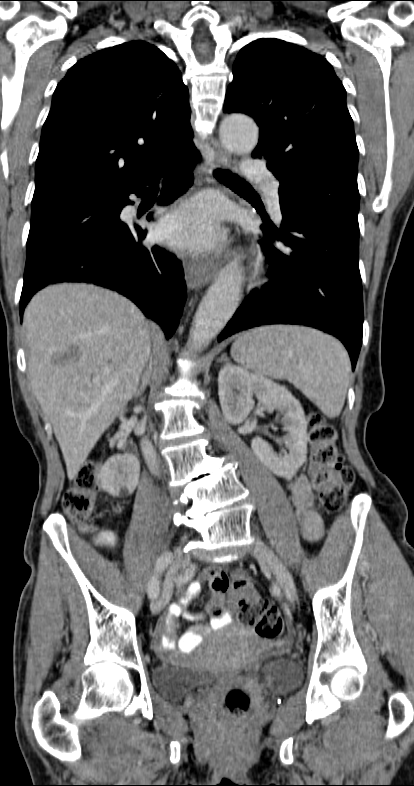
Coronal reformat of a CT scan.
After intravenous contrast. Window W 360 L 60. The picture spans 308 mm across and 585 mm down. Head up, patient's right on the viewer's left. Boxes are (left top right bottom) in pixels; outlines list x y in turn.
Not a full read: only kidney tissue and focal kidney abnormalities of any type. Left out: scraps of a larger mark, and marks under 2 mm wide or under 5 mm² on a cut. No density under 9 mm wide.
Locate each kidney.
The right renal parenchyma is at (94 452 142 498). Left kidney (216 363 310 482).
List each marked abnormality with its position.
The right kidney has a focal abnormality of 8 x 8 mm, lower pole, at (118 485 131 497).
No focal abnormality is recorded in the left kidney on this cut.